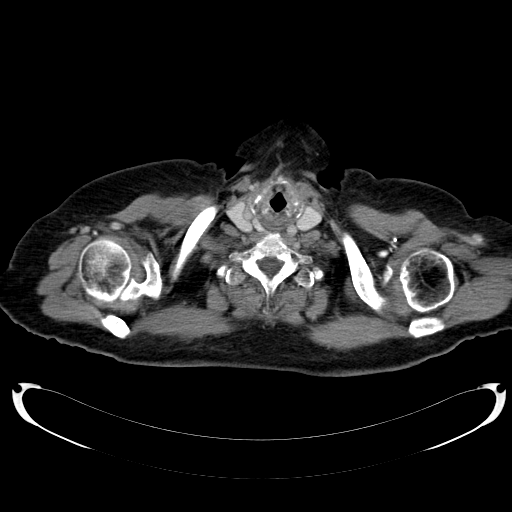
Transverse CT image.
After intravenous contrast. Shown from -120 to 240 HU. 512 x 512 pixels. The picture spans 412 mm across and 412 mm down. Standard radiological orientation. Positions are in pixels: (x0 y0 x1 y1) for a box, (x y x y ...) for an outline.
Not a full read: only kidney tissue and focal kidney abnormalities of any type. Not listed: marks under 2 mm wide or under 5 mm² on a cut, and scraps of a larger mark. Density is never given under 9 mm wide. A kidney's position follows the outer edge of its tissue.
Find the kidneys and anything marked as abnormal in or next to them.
The slice lies above the level of the kidneys, by roughly 26 cm; no kidney tissue is cut.